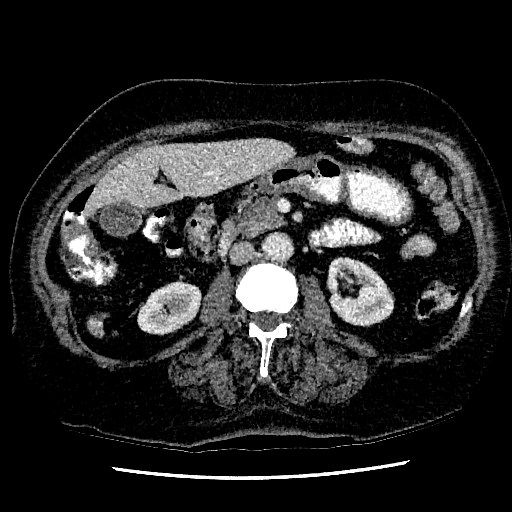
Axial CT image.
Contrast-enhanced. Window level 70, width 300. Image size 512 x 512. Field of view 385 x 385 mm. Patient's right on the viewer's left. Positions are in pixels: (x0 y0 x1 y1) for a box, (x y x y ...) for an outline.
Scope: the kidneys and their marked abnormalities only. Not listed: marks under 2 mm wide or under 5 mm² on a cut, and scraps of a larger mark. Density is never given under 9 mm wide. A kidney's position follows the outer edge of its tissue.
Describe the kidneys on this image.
Right kidney (136 280 203 336), at the level of its lower third. Left kidney (324 255 396 328).
No focal abnormality is marked in either kidney on this image.